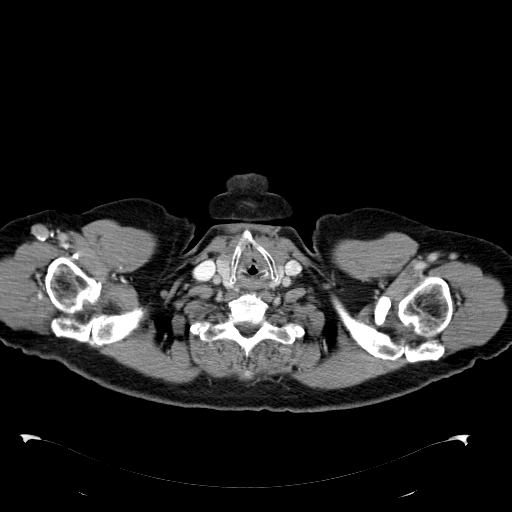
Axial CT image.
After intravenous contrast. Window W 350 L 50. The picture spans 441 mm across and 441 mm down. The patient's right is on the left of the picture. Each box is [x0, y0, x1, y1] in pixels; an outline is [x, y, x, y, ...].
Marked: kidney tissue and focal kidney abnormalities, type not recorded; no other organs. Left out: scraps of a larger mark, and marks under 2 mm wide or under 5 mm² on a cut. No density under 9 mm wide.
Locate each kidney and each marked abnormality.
No kidney is on this slice, which lies roughly 26 cm above the level of the kidneys.